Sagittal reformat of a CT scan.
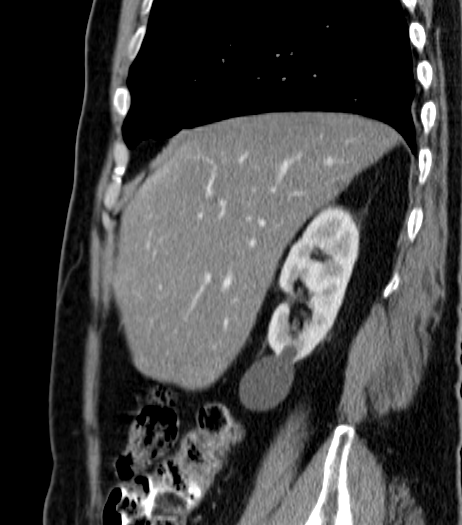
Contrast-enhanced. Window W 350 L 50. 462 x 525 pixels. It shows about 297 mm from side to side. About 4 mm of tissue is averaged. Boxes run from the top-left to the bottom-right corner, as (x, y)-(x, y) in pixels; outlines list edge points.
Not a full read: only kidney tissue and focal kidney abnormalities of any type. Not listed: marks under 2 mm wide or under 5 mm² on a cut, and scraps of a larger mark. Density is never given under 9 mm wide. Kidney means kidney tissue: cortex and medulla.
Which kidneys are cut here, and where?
Right kidney tissue: outline (334, 207) (341, 208) (349, 214) (357, 228) (359, 238) (358, 255) (353, 265) (353, 270) (351, 272) (347, 287) (344, 292) (342, 303) (332, 325) (324, 338) (307, 355) (305, 355) (301, 359) (296, 359) (298, 351) (301, 349) (294, 342) (292, 341) (283, 348) (279, 355) (269, 342) (269, 325) (276, 309) (281, 304) (290, 304) (290, 315) (288, 317) (288, 320) (292, 326) (297, 327) (296, 331) (291, 331) (290, 332) (293, 334) (301, 331) (304, 327) (304, 322) (309, 322) (312, 320) (314, 318) (313, 314) (315, 312) (315, 295) (313, 290) (301, 282) (295, 283) (292, 289) (282, 289) (280, 287) (280, 277) (282, 270) (287, 263) (288, 255) (293, 246) (301, 238) (307, 227) (323, 210).
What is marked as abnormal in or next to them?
The right kidney has an abnormality of 52 by 29 mm, anterior lower pole, outline (290, 341) (295, 342) (301, 349) (298, 352) (297, 357) (293, 360) (294, 374) (287, 395) (276, 406) (267, 411) (252, 411) (247, 409) (240, 398) (239, 388) (241, 386) (242, 379) (250, 369) (250, 367) (259, 359) (264, 357) (277, 356) (283, 347); attenuation near 10 HU, near water density.